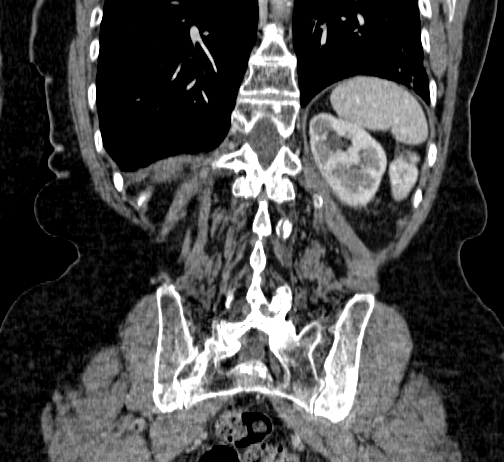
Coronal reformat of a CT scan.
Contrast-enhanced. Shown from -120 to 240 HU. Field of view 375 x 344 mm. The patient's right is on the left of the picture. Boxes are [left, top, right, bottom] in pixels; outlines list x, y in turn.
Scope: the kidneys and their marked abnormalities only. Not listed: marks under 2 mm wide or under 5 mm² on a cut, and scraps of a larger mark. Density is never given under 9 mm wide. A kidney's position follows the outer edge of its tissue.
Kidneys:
No right kidney on this image. Left kidney tissue: outline [320, 113, 329, 113, 337, 119, 347, 119, 354, 125, 359, 125, 382, 147, 386, 154, 387, 167, 385, 173, 382, 175, 380, 185, 375, 195, 368, 202, 361, 206, 355, 206, 353, 204, 346, 202, 339, 196, 336, 191, 332, 189, 314, 159, 311, 149, 309, 129, 313, 117].